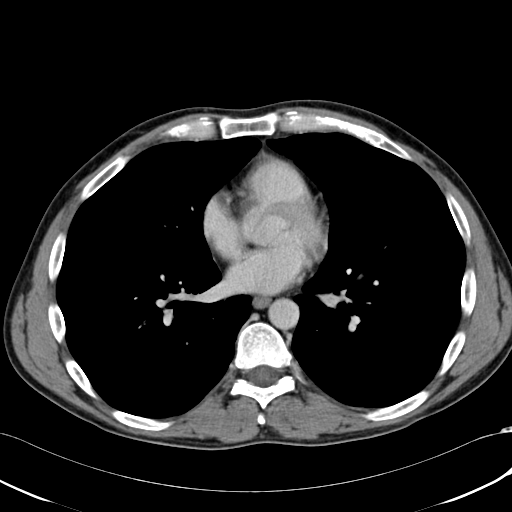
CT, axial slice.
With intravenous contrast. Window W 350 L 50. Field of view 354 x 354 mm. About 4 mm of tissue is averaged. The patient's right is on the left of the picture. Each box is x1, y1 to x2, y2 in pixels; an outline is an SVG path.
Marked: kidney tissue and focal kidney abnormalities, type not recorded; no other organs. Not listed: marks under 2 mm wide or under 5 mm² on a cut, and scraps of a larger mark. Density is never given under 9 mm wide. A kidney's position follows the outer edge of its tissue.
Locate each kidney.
This slice is about 12 cm above the level of the kidneys and shows no kidney.
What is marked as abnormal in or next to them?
None.